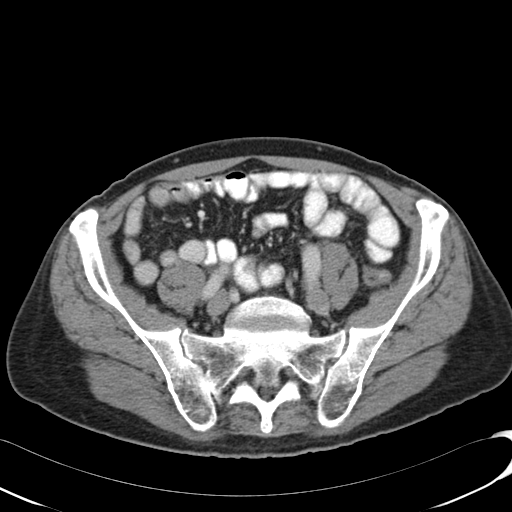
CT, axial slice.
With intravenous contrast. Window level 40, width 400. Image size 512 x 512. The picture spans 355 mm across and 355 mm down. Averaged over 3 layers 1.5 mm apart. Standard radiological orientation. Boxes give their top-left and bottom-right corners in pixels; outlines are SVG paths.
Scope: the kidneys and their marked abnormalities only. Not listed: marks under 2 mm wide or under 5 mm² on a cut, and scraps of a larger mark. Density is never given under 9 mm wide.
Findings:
No kidney is on this slice, which lies about 7 cm below the level of the kidneys.